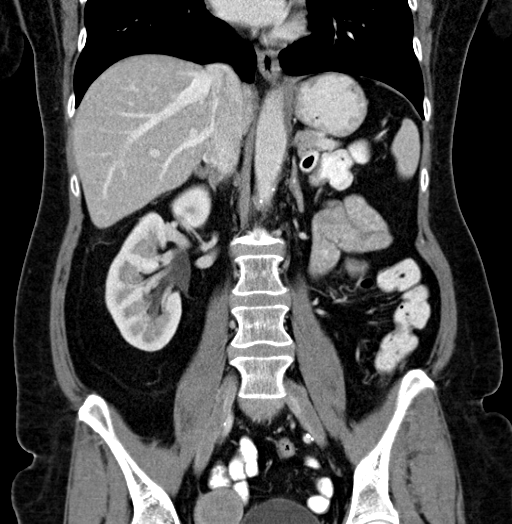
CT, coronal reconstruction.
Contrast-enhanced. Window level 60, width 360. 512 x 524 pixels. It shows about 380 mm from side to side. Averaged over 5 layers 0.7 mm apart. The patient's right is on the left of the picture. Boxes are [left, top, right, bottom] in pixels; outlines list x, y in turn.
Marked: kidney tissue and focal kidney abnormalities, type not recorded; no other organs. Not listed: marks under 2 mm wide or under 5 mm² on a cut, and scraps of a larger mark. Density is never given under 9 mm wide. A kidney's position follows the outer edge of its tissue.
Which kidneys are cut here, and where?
Right kidney tissue: in two parts, outline [149, 212, 156, 212, 164, 220, 164, 230, 167, 242, 156, 250, 160, 255, 158, 261, 153, 268, 142, 278, 140, 281, 146, 287, 144, 293, 156, 309, 150, 312, 148, 314, 152, 317, 160, 315, 167, 301, 165, 295, 171, 291, 178, 291, 182, 298, 182, 316, 178, 328, 168, 344, 161, 350, 156, 352, 145, 352, 139, 350, 130, 345, 124, 339, 110, 316, 105, 299, 105, 282, 113, 259, 121, 249, 123, 242, 130, 234, 135, 224, 146, 213] and outline [192, 187, 207, 188, 210, 195, 211, 210, 206, 222, 200, 228, 196, 228, 189, 232, 182, 229, 174, 218, 175, 214, 172, 209, 172, 204, 182, 192]. The left kidney is not seen on this cut.
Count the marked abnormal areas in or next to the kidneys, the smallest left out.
None.
The right kidney shows no marked lesion here.